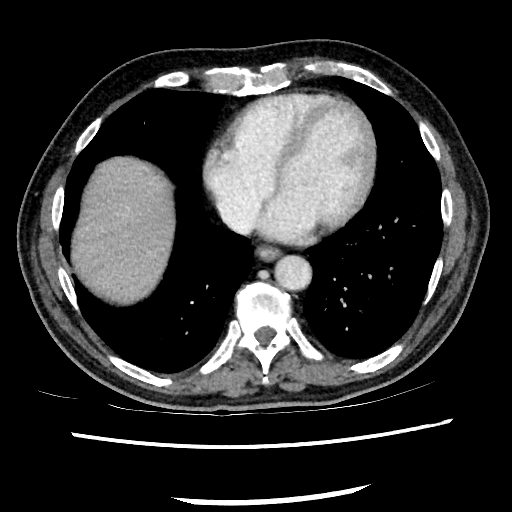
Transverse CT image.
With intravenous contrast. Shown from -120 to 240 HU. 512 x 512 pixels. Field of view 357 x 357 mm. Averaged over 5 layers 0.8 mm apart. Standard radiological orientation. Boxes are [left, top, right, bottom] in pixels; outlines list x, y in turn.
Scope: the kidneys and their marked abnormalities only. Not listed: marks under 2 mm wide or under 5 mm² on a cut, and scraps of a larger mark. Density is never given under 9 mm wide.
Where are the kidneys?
This slice is roughly 7 cm above the level of the kidneys and shows no kidney.
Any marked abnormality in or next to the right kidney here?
No.
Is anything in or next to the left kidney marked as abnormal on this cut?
No.